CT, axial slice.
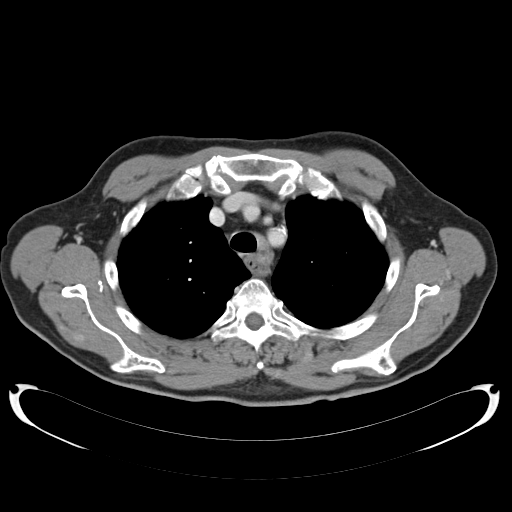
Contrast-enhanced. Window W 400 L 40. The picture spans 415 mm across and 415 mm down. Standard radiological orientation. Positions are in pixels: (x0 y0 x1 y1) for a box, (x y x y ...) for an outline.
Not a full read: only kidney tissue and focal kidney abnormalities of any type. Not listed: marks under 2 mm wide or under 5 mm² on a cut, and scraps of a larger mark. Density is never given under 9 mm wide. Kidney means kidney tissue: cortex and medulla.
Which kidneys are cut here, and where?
The slice lies above the level of the kidneys, by about 20 cm; no kidney tissue is cut.
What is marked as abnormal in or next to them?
None.